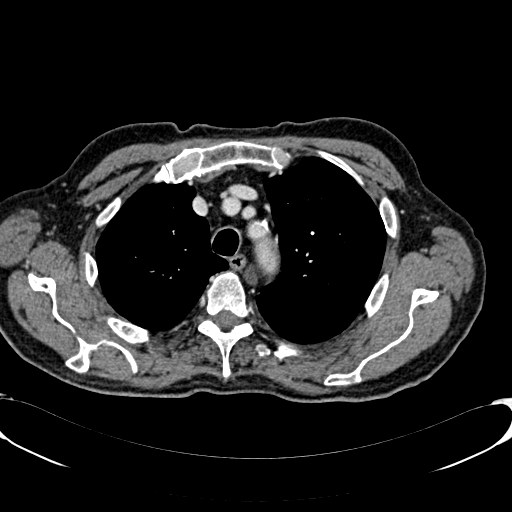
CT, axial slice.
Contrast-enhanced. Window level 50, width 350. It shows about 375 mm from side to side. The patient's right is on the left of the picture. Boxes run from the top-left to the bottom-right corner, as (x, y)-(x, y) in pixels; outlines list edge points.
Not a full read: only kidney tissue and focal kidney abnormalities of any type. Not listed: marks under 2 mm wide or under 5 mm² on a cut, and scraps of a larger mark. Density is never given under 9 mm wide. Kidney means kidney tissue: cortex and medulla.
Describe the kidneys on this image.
The slice lies above the level of the kidneys, by about 22 cm; no kidney tissue is cut.